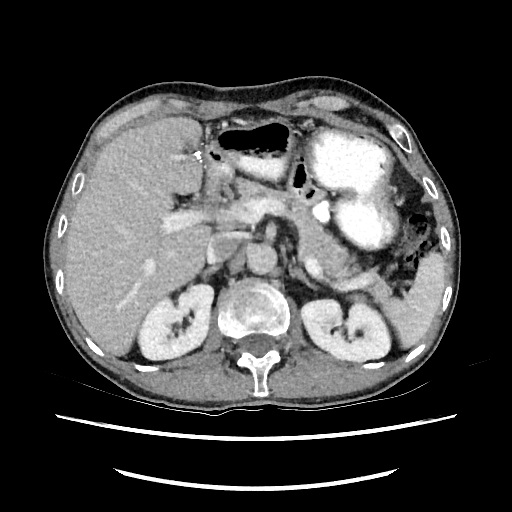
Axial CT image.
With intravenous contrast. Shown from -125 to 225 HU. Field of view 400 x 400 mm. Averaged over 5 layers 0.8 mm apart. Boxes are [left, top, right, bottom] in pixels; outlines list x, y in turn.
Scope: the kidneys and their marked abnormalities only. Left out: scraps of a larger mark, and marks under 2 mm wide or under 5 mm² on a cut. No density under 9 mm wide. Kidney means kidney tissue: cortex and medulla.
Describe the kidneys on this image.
Right kidney tissue: outline [194, 285, 210, 285, 214, 289, 214, 298, 210, 310, 211, 322, 207, 330, 207, 335, 204, 343, 198, 348, 196, 347, 192, 351, 187, 352, 182, 356, 176, 357, 174, 359, 164, 361, 147, 360, 138, 345, 138, 334, 149, 309, 162, 299, 170, 298, 173, 301, 176, 310, 178, 306, 179, 298, 185, 291]. Left kidney tissue: outline [317, 299, 334, 299, 333, 300, 339, 304, 339, 314, 336, 318, 331, 318, 327, 322, 326, 326, 337, 339, 346, 341, 348, 343, 354, 342, 362, 337, 361, 330, 350, 325, 347, 322, 349, 308, 351, 311, 354, 305, 360, 305, 376, 313, 385, 324, 391, 339, 391, 346, 386, 355, 383, 358, 372, 360, 339, 360, 344, 359, 336, 358, 330, 351, 320, 346, 313, 340, 309, 330, 304, 325, 303, 319, 301, 317, 302, 308, 305, 304].
No abnormality is recorded in either kidney on this cut.